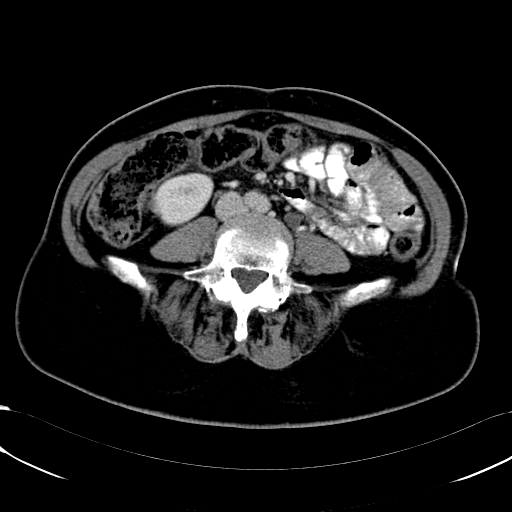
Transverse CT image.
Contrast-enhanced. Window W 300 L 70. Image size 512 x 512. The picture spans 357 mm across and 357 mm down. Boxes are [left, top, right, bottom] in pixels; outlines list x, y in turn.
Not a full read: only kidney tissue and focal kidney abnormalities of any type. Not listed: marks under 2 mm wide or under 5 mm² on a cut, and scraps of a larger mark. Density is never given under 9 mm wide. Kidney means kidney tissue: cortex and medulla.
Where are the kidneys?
Right kidney [154, 172, 216, 227], cut through its lower pole. No left kidney on this image.
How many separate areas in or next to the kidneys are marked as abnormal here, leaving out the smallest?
None.
The right kidney shows no marked lesion here.